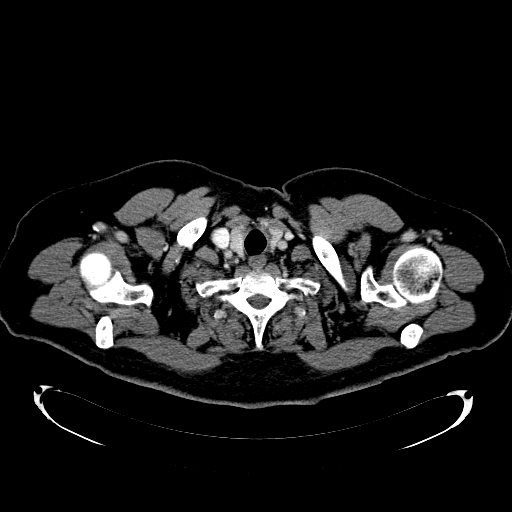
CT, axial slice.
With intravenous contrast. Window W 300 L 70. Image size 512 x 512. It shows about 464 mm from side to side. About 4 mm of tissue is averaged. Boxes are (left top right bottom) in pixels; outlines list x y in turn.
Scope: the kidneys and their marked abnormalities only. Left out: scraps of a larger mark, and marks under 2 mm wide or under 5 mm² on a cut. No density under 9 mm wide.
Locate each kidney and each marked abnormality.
No kidney is on this slice, which lies roughly 28 cm above the level of the kidneys.